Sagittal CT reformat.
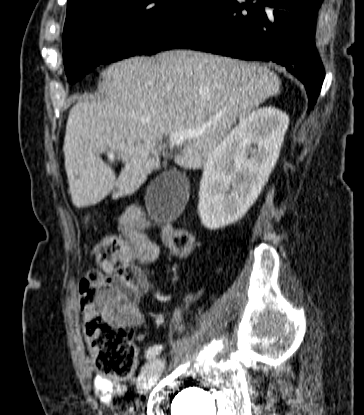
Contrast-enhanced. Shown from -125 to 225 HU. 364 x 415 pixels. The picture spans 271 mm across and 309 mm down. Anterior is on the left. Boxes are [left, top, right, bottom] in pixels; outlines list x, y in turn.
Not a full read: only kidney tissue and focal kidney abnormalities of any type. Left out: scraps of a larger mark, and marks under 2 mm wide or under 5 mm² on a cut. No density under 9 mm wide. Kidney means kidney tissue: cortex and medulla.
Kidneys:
Right kidney [196, 105, 291, 232].
No focal abnormality is marked in the right kidney on this image.